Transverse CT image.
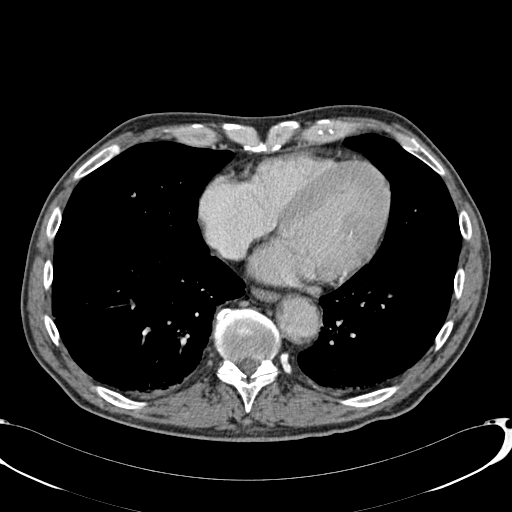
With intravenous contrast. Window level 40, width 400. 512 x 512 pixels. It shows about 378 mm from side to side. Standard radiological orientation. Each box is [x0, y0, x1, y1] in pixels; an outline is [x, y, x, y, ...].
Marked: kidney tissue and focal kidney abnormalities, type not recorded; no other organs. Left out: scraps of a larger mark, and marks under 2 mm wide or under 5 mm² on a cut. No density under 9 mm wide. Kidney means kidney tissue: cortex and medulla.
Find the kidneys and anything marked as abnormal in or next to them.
The slice lies above the level of the kidneys, by roughly 9 cm; no kidney tissue is cut.